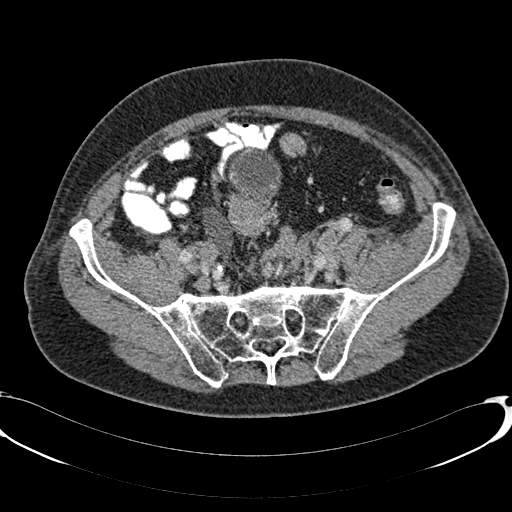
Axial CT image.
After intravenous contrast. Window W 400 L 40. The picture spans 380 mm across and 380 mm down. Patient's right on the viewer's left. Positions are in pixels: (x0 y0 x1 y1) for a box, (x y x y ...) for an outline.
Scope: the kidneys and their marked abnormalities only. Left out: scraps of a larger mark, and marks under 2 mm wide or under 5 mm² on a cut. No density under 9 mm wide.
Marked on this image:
No kidney is on this slice, which lies about 8 cm below the level of the kidneys.